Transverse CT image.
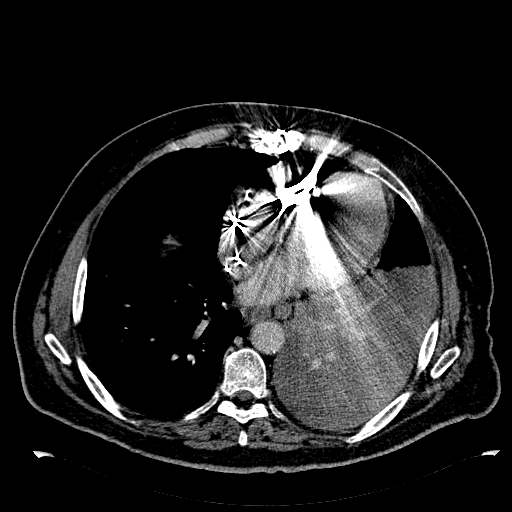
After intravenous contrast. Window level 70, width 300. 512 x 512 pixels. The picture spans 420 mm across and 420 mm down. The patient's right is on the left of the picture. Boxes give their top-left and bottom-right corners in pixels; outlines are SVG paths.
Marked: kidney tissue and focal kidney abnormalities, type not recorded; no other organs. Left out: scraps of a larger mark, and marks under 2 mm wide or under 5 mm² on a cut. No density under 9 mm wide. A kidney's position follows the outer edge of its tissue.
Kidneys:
This slice is roughly 12 cm above the level of the kidneys and shows no kidney.